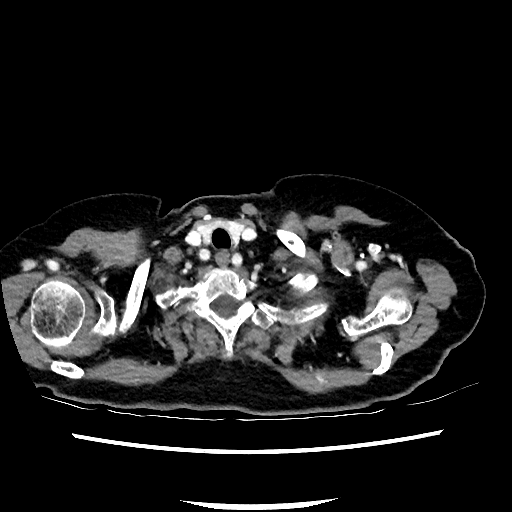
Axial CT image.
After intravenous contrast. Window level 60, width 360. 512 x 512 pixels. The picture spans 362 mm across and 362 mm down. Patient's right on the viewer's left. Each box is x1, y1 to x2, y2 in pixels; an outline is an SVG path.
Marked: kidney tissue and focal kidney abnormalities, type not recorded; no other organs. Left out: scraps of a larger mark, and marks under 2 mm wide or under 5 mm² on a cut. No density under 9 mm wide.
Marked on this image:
This slice is about 27 cm above the level of the kidneys and shows no kidney.